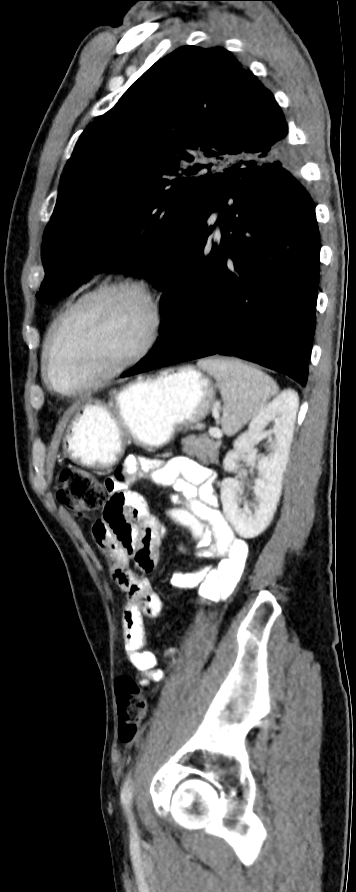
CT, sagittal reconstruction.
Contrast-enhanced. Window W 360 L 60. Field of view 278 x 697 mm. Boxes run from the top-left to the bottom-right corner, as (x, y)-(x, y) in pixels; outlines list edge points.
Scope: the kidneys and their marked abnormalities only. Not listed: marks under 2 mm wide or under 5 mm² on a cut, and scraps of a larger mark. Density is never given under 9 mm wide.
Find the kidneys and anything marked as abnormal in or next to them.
Left kidney tissue: (218, 388)-(301, 541).
No focal abnormality is marked in the left kidney on this image.